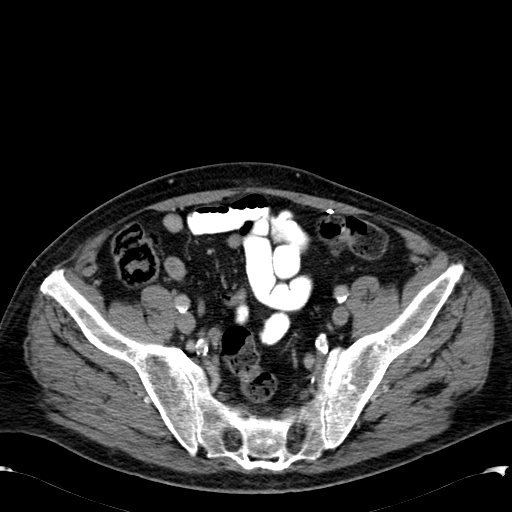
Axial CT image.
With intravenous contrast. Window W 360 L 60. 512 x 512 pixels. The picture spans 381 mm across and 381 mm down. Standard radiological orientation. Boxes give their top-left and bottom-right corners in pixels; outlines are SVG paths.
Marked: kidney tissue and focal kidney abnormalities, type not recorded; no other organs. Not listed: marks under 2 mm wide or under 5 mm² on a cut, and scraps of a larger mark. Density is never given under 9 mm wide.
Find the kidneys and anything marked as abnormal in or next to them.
No kidney is on this slice, which lies roughly 11 cm below the level of the kidneys.